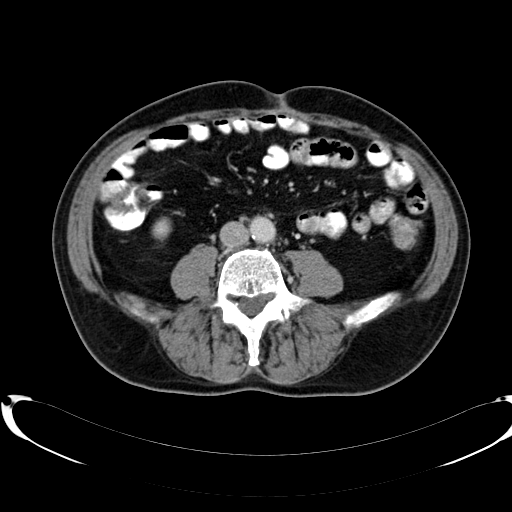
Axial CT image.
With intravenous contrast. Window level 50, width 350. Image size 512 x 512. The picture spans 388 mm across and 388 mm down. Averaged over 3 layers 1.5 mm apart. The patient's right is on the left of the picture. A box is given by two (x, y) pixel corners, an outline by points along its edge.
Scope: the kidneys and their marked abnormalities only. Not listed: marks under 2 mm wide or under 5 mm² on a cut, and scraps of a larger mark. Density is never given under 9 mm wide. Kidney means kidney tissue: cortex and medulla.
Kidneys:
Right kidney tissue: outline (163, 218) (168, 218) (170, 221) (170, 234) (165, 240) (161, 241) (154, 238) (153, 226) (156, 223) (157, 220), cut through its lower third. The left kidney ends at about this level.
No focal abnormality is recorded in the right kidney on this cut.